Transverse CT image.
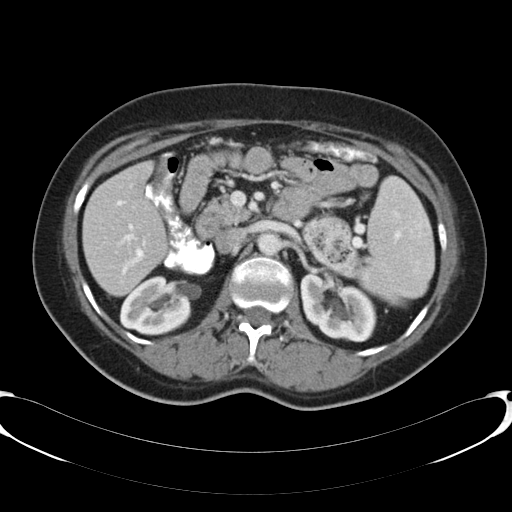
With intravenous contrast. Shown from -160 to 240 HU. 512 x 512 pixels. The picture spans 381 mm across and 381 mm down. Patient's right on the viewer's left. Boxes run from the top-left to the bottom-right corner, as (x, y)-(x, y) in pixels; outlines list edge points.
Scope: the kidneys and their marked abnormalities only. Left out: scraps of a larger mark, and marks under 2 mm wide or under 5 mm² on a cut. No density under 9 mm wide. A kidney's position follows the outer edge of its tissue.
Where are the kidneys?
The right renal parenchyma is at (118, 275)-(192, 336). Left kidney tissue: (299, 273)-(377, 344).
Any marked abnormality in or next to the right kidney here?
No. No focal abnormality is marked in the right kidney on this image.
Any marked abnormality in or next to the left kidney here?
No. No lesion is recorded in the left kidney on this cut.